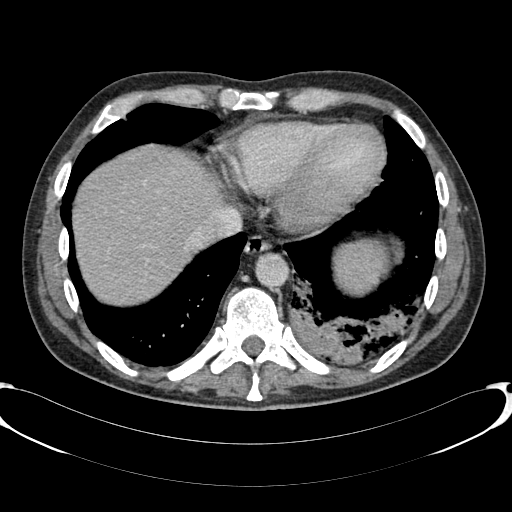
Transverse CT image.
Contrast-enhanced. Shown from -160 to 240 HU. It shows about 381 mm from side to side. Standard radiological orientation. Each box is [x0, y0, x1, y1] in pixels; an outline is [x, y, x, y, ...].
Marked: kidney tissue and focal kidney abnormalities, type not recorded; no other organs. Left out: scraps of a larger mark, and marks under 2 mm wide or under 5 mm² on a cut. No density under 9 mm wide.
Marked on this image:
This slice is about 5 cm above the level of the kidneys and shows no kidney.